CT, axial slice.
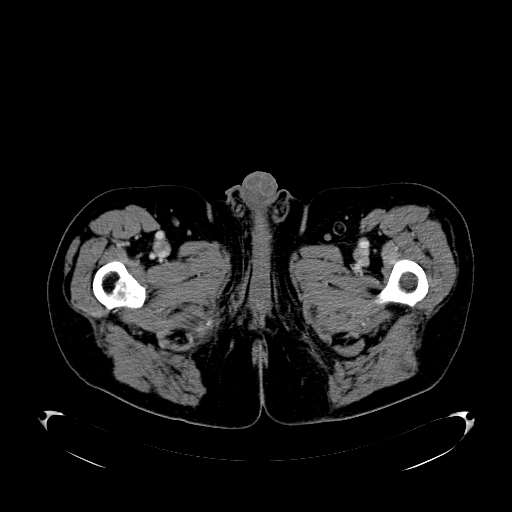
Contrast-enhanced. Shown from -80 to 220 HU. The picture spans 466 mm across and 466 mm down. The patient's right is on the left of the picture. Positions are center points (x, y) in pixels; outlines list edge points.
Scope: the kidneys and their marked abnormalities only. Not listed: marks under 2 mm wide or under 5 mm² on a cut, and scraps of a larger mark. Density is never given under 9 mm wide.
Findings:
The slice lies below the level of the kidneys, by about 29 cm; no kidney tissue is cut.